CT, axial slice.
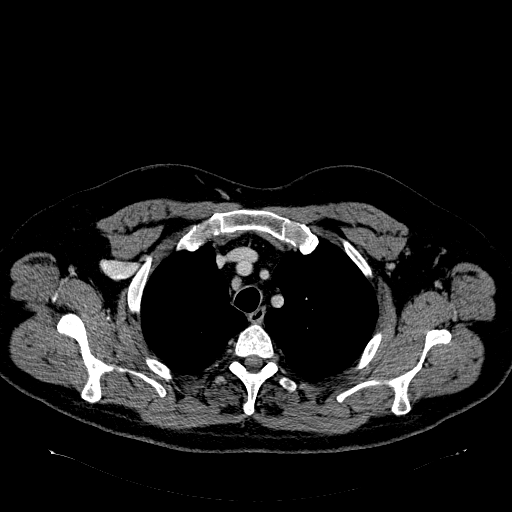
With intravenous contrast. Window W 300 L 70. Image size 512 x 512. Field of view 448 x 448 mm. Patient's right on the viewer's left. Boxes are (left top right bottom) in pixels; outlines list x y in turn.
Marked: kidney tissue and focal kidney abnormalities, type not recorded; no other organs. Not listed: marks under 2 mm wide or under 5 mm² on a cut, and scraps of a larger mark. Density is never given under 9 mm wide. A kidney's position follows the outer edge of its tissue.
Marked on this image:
No kidney is on this slice, which lies roughly 24 cm above the level of the kidneys.